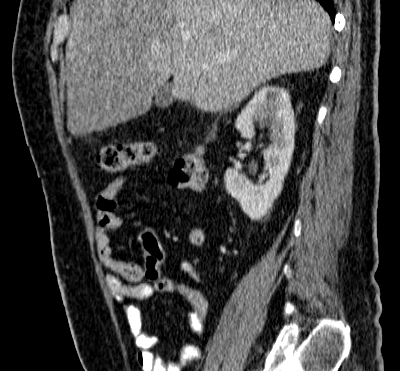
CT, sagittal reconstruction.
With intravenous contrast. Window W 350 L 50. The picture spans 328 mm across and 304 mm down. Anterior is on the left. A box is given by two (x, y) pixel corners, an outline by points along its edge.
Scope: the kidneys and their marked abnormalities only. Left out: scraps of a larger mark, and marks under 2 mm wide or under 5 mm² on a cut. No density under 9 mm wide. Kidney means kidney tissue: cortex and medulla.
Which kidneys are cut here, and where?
Right kidney (223, 84)-(298, 221).
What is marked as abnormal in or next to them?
Lesion of the right kidney, upper pole, 9 mm, at (266, 89)-(278, 102).
Right renal lesion, at (269, 131)-(277, 136); seen only at its margin on this cut.